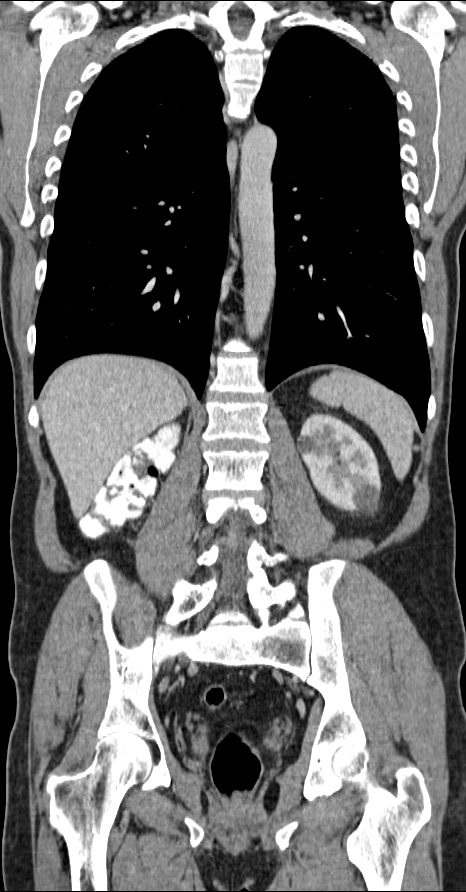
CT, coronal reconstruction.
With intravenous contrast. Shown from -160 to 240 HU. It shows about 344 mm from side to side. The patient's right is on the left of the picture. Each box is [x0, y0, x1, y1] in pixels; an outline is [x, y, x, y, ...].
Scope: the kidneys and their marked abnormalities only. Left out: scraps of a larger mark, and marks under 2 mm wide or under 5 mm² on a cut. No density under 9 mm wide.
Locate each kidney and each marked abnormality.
No right kidney on this image. Left kidney tissue: outline [314, 414, 328, 414, 335, 419, 341, 421, 364, 439, 372, 449, 378, 465, 381, 490, 378, 490, 375, 486, 364, 484, 354, 493, 353, 496, 353, 500, 356, 506, 360, 510, 372, 510, 373, 512, 370, 514, 363, 514, 361, 512, 355, 512, 353, 510, 345, 510, 339, 506, 336, 506, 319, 492, 312, 483, 311, 477, 309, 475, 309, 470, 307, 465, 304, 463, 303, 453, 311, 453, 315, 451, 320, 442, 318, 439, 314, 435, 312, 437, 302, 437, 301, 435, 303, 425].
18 by 13 mm focal lesion of the left kidney, medial upper pole, at [295, 434, 321, 454]; mean about 20 HU, hypodense to the adjacent parenchyma (105 HU). 22 by 21 mm focal lesion of the left kidney, lateral part, at [352, 483, 383, 511]; attenuation near 25 HU, darker than the nearby kidney tissue (about 130 HU).
Summary: two marked focal lesions; the largest, on the left, measures 22 by 21 mm.